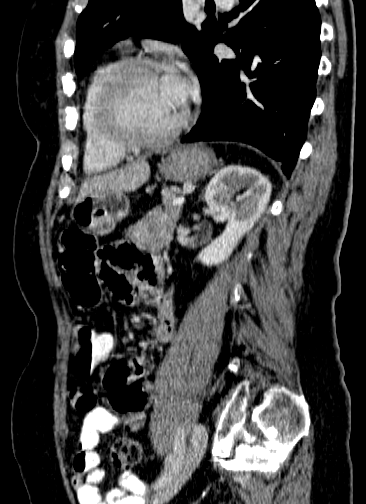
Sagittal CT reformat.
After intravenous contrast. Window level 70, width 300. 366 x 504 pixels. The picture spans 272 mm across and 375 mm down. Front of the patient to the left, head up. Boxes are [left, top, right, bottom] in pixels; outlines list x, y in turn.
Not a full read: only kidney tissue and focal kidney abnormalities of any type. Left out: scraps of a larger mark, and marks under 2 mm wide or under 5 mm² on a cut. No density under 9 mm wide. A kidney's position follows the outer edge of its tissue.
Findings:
The left renal parenchyma is at [197, 161, 274, 266].
No abnormality is recorded in the left kidney on this cut.